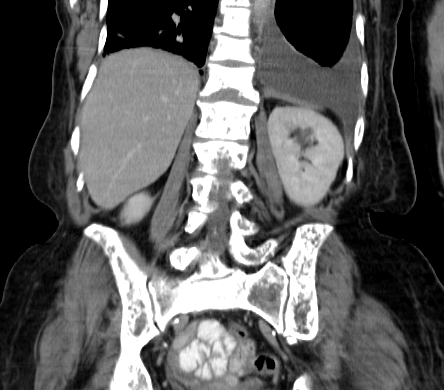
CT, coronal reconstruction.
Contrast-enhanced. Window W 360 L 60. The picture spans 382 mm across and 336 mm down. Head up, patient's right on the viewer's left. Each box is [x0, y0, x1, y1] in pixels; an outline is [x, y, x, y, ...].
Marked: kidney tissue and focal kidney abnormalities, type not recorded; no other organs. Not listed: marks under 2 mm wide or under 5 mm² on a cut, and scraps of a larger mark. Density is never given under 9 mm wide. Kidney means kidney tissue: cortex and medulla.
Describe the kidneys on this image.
The right renal parenchyma is at [119, 190, 155, 227]. Left kidney tissue: [266, 104, 346, 207].
Left renal focal lesion, upper pole, at [277, 103, 287, 109]. 0.9 x 0.8 cm focal lesion of the left kidney, at [303, 126, 315, 137].
No focal lesion is recorded in the right kidney on this cut.